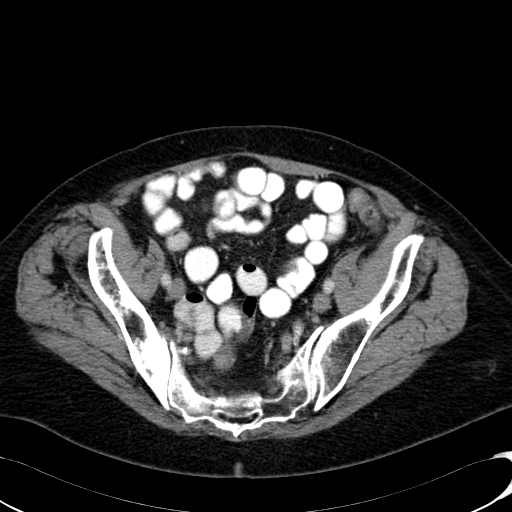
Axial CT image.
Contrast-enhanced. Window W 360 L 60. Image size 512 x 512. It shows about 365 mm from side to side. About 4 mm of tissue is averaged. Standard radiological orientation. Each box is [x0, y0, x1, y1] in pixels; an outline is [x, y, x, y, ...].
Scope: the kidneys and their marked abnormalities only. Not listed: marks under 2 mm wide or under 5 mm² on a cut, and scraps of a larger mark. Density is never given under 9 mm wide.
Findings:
This slice is roughly 8 cm below the level of the kidneys and shows no kidney.